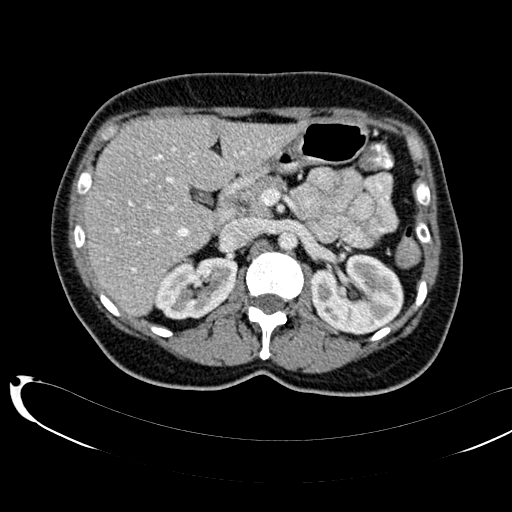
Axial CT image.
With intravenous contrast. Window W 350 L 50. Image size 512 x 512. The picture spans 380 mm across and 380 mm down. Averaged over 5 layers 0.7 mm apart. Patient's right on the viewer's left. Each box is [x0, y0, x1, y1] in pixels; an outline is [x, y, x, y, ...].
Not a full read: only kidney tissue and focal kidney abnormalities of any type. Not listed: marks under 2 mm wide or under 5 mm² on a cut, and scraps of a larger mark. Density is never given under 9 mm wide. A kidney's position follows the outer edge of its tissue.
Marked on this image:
The right renal parenchyma is at [156, 256, 239, 321]. Left kidney [310, 253, 405, 335].
No focal abnormality is marked in either kidney on this image.